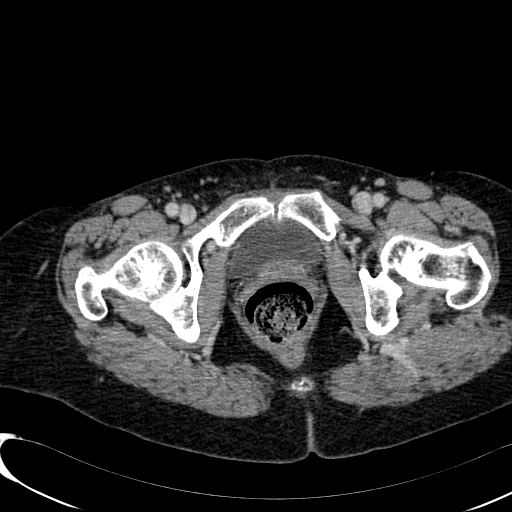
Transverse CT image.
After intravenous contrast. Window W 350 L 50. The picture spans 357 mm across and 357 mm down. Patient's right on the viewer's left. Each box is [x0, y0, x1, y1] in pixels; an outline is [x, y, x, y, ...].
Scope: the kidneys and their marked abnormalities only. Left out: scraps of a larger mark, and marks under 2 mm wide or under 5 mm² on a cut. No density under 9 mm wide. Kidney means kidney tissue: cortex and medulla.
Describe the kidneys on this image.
This slice is about 18 cm below the level of the kidneys and shows no kidney.